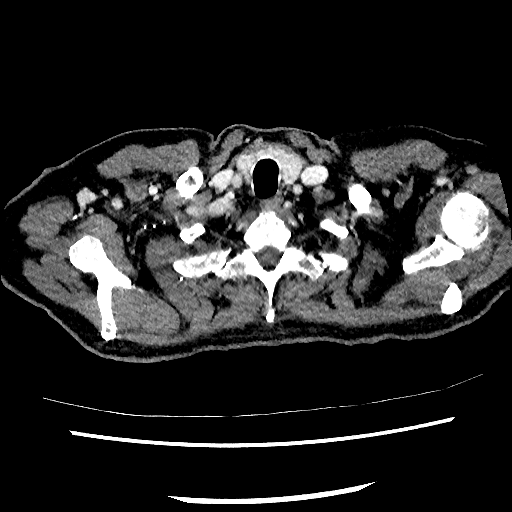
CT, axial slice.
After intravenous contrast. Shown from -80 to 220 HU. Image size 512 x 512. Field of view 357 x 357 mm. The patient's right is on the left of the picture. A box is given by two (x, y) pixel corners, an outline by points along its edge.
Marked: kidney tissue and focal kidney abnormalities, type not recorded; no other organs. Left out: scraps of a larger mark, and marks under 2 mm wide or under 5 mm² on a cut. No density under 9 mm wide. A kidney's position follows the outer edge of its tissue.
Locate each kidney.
The slice lies above the level of the kidneys, by roughly 25 cm; no kidney tissue is cut.
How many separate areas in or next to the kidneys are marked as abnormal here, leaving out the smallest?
None.